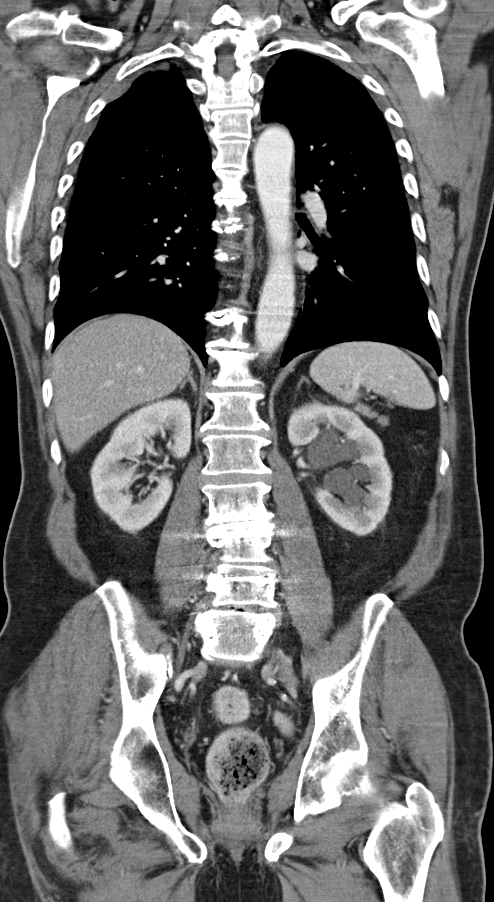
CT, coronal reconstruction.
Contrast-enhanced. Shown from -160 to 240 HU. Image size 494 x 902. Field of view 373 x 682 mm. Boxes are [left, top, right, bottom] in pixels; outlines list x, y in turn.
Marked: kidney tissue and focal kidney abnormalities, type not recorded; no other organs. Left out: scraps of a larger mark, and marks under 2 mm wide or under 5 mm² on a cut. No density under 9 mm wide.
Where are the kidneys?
Right kidney [88, 397, 194, 534]. Left kidney tissue: [286, 401, 394, 538].
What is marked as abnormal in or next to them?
No focal abnormality is marked in either kidney on this image.